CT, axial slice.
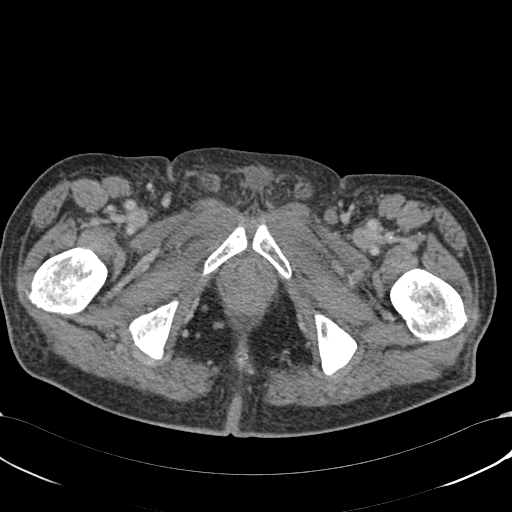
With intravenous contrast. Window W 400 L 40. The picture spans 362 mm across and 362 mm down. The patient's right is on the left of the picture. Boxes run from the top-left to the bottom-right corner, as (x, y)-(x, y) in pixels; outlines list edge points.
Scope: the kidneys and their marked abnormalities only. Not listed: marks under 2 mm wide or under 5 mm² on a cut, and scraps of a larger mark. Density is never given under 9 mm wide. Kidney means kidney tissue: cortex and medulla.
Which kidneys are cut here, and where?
This slice is about 20 cm below the level of the kidneys and shows no kidney.
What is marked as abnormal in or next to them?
None.